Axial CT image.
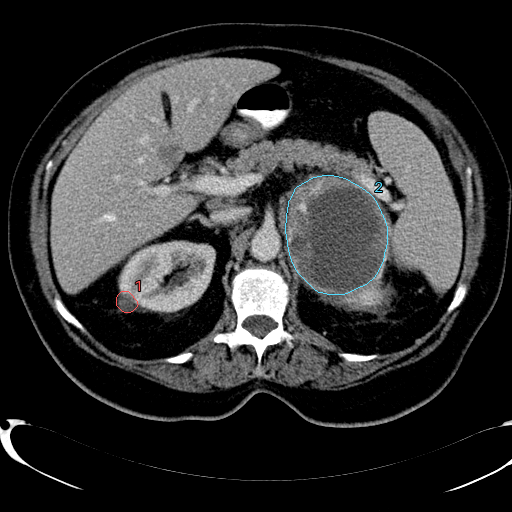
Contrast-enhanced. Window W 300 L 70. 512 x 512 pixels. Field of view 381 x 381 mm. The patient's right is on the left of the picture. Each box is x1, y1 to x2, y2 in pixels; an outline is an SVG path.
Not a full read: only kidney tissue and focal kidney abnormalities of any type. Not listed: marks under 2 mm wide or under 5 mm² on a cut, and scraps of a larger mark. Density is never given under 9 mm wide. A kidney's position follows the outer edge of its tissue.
Right kidney tissue: outline M173 241H187L192 243H199L200 245L202 243L203 245L211 246L215 250L216 259L210 284L208 285L207 289L204 291L202 297L198 301H196L194 304L186 306L183 309L177 310L176 312L160 313L156 310L141 308L139 305L136 304V302L128 293H121L120 277L122 270L124 269L129 259L138 251L145 249L149 246L160 245L161 243Z; the slice crosses its upper pole. Left kidney tissue: x1=344 y1=285 x2=383 y2=307.
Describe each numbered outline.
1. 15 by 12 mm focal lesion of the right kidney, posterolateral part, average density 30 HU, hypodense to the adjacent parenchyma (120 HU).
2. Mass next to the left kidney, 88 by 74 mm, more likely adrenal than renal; average density 30 HU, hypodense to the adjacent parenchyma (95 HU).